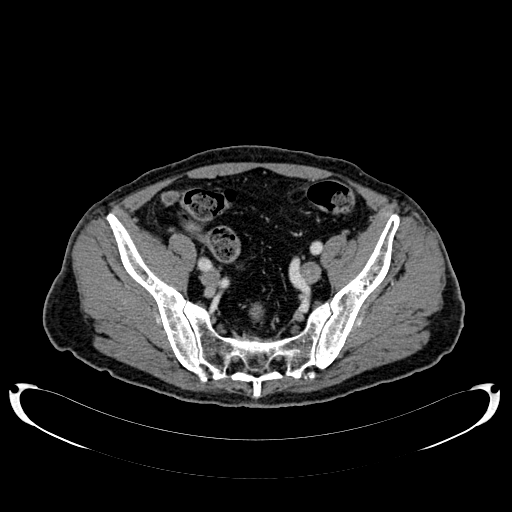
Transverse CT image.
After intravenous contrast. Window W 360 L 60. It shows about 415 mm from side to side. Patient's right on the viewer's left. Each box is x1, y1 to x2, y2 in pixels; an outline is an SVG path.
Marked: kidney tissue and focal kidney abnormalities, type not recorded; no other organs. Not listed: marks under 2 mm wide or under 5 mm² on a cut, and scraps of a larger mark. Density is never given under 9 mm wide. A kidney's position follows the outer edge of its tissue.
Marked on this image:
No kidney is on this slice, which lies about 11 cm below the level of the kidneys.